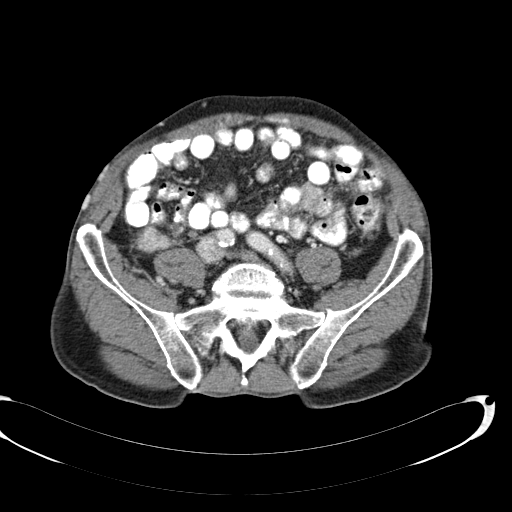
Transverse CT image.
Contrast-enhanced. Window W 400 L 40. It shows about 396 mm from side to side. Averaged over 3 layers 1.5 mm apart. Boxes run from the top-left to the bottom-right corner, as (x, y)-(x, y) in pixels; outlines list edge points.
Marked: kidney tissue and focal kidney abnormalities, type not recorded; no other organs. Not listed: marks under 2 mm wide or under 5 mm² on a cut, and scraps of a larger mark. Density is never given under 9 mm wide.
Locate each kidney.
This slice is about 6 cm below the level of the kidney and shows no kidney.
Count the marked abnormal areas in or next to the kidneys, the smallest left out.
None.